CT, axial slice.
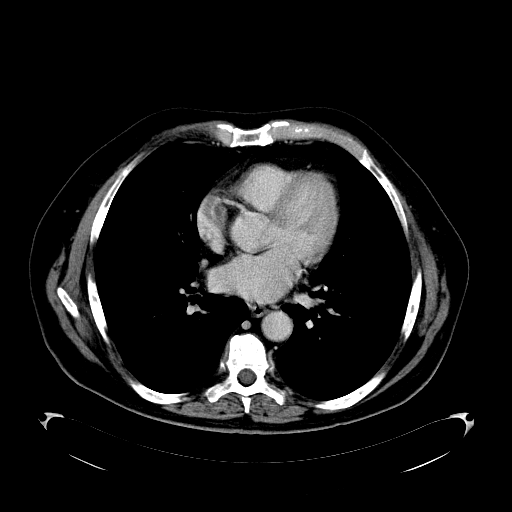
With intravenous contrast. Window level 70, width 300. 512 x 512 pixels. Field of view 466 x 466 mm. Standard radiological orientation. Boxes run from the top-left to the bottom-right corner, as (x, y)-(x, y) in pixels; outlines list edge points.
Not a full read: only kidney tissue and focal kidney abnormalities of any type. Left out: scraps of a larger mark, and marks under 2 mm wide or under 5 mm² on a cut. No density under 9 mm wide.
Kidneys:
The slice lies above the level of the kidneys, by roughly 15 cm; no kidney tissue is cut.